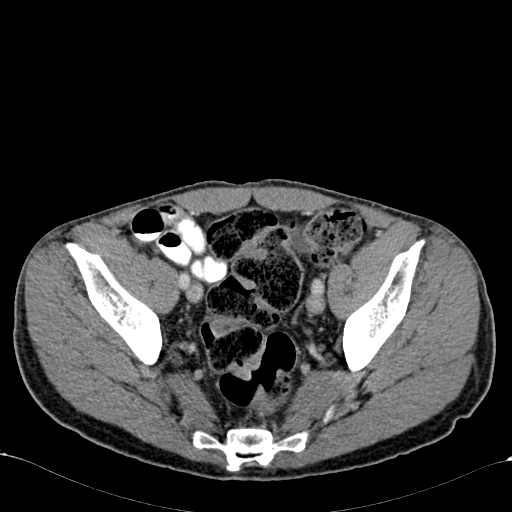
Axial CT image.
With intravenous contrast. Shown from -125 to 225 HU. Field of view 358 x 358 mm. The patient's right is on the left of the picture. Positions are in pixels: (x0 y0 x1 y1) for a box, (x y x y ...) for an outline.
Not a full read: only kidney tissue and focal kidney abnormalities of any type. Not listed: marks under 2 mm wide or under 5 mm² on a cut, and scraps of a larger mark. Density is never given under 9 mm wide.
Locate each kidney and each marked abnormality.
This slice is about 12 cm below the level of the kidney and shows no kidney.